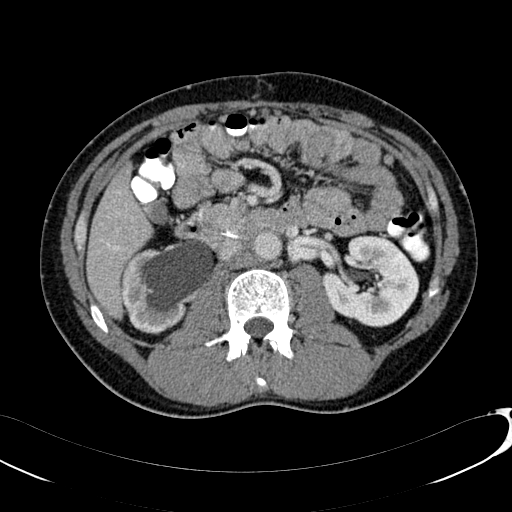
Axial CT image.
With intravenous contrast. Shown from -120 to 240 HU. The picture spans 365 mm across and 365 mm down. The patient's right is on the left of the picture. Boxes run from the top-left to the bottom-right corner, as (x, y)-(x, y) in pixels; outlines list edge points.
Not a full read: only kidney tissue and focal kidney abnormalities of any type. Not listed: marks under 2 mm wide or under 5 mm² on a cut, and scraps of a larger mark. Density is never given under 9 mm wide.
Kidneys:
Right kidney (121, 249)-(189, 335), at the level of its mid portion. Left kidney tissue: (322, 235)-(420, 327); the slice crosses its mid portion.
No abnormality is recorded in either kidney on this cut.